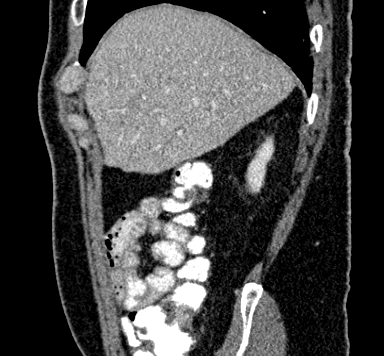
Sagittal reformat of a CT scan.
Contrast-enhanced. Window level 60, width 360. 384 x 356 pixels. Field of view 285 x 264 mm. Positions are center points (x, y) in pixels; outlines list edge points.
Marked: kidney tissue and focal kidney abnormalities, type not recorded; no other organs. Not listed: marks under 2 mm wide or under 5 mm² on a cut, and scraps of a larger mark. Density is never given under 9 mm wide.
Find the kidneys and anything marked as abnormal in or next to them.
Right kidney tissue: outline (268, 138) (274, 138) (275, 139) (275, 146) (272, 155) (266, 166) (262, 186) (259, 190) (253, 191) (248, 188) (248, 178) (249, 177) (247, 173) (248, 172) (247, 167) (251, 165) (255, 157) (260, 152) (264, 141).
No focal abnormality is marked in the right kidney on this image.